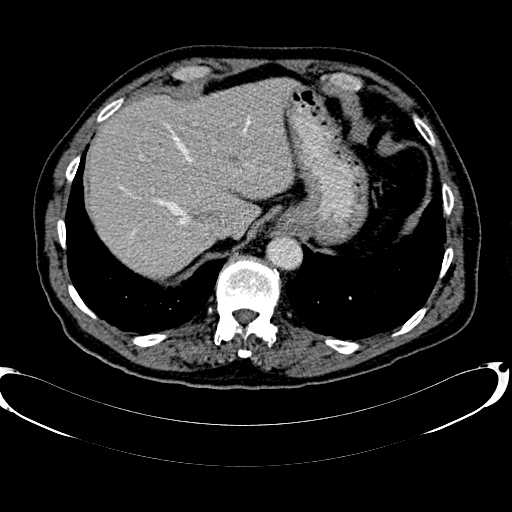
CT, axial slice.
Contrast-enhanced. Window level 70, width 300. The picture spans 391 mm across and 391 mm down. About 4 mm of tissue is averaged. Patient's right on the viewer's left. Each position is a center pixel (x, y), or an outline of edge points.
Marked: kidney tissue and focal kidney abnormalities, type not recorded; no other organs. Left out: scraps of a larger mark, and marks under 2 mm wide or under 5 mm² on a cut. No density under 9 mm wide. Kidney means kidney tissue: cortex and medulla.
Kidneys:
This slice is roughly 3 cm above the level of the kidneys and shows no kidney.